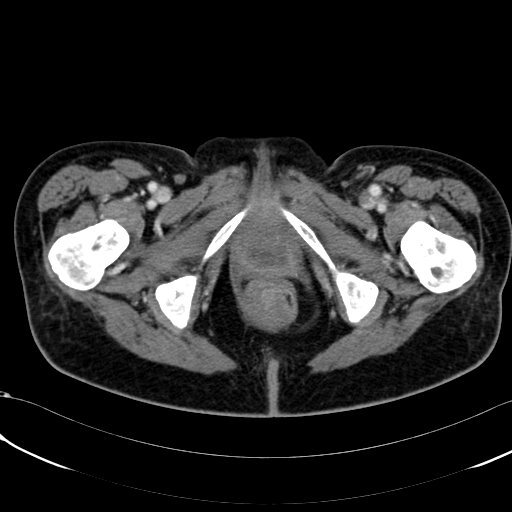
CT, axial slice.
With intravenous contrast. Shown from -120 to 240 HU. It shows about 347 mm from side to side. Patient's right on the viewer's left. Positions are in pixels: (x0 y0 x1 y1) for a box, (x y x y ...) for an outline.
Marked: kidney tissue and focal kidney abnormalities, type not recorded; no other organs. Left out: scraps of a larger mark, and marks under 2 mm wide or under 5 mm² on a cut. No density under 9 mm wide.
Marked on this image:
No kidney is on this slice, which lies roughly 18 cm below the level of the kidneys.